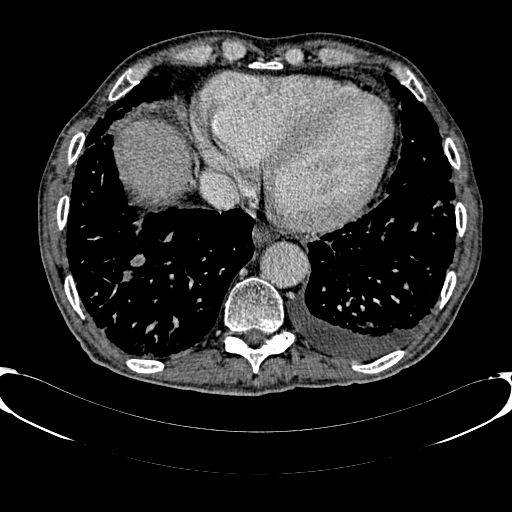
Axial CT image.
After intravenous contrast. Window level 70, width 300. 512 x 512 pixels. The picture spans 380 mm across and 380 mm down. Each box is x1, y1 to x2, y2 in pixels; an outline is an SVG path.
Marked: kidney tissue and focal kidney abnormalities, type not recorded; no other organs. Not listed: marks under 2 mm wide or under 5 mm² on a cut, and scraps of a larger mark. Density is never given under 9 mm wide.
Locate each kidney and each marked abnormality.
No kidney is on this slice, which lies roughly 4 cm above the level of the kidneys.